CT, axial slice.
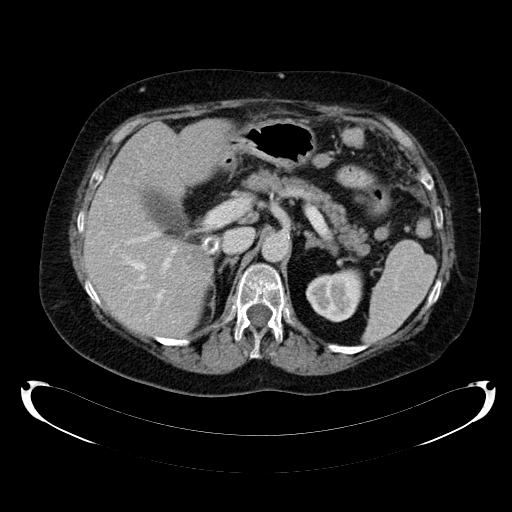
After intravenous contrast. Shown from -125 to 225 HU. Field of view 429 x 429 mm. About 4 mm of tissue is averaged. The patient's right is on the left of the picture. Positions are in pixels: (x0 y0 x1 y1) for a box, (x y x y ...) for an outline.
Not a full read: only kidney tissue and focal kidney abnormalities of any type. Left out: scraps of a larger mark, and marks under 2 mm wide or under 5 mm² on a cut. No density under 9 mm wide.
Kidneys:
No right kidney on this image. Left kidney tissue: outline (347 270 358 272 360 279 362 280 362 295 360 296 359 302 354 313 343 321 332 321 324 316 317 314 311 307 307 298 308 285 317 277 325 276 326 274 330 276 331 274), at the level of its upper third.
The left kidney shows no marked lesion here.